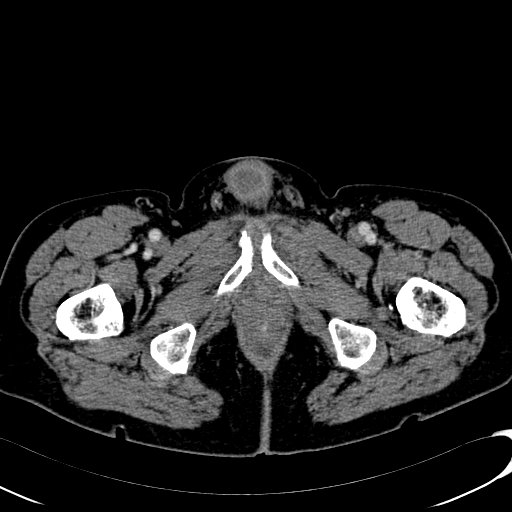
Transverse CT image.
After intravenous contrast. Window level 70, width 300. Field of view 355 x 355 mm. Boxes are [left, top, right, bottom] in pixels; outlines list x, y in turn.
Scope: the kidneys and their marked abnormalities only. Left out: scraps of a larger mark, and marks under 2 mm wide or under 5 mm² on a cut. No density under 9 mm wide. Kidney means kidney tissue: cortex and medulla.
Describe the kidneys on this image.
This slice is roughly 21 cm below the level of the kidneys and shows no kidney.